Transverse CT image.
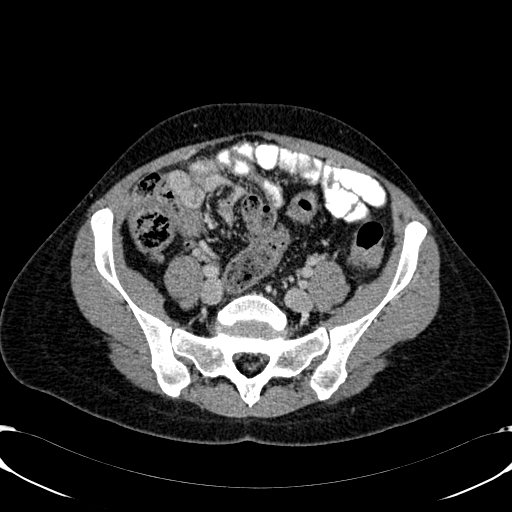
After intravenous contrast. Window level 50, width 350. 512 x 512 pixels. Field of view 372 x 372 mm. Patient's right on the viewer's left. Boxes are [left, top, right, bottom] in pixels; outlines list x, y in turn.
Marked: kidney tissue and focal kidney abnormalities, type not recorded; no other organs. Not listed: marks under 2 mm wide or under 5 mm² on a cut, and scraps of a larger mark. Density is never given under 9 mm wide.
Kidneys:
The slice lies below the level of the kidneys, by roughly 6 cm; no kidney tissue is cut.